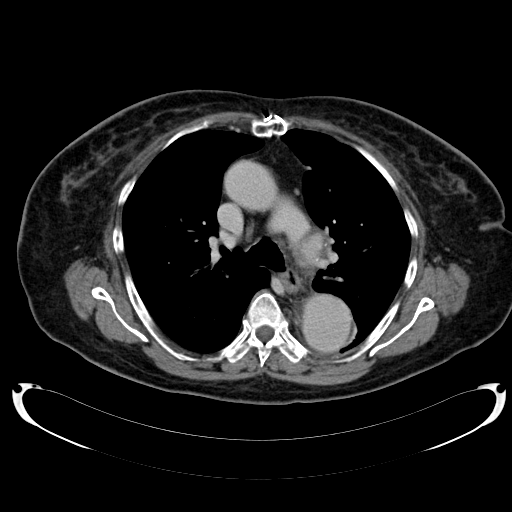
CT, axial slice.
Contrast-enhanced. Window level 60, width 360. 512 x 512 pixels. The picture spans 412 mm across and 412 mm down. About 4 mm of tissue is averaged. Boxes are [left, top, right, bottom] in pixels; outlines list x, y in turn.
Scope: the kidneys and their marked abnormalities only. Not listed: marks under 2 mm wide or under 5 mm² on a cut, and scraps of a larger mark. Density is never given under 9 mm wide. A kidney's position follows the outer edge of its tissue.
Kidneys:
This slice is about 16 cm above the level of the kidneys and shows no kidney.